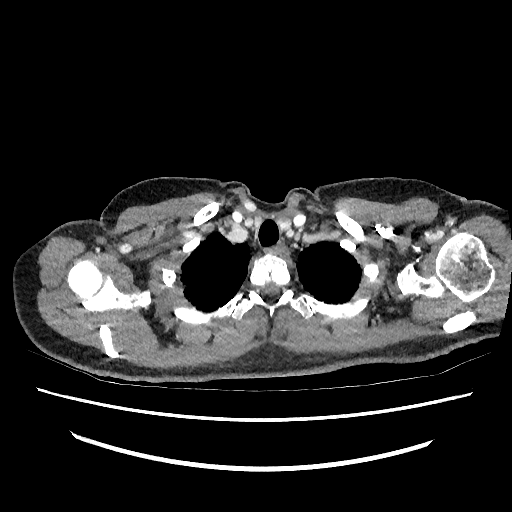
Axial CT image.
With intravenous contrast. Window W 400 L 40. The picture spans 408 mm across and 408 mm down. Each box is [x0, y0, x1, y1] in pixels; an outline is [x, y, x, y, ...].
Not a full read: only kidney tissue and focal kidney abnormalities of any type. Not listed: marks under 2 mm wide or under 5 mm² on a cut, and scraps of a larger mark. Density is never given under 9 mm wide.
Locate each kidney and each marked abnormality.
No kidney is on this slice, which lies about 25 cm above the level of the kidneys.